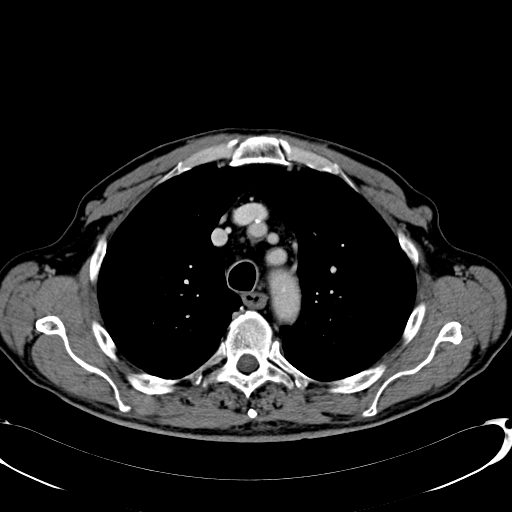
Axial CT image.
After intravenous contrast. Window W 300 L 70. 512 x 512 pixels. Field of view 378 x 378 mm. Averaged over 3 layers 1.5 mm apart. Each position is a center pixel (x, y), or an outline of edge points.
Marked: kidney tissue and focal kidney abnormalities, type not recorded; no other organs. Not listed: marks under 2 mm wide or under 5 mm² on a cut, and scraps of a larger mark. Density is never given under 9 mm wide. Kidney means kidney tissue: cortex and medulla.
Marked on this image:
This slice is roughly 24 cm above the level of the kidneys and shows no kidney.